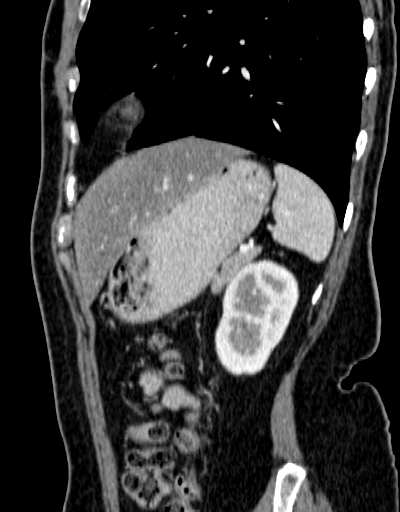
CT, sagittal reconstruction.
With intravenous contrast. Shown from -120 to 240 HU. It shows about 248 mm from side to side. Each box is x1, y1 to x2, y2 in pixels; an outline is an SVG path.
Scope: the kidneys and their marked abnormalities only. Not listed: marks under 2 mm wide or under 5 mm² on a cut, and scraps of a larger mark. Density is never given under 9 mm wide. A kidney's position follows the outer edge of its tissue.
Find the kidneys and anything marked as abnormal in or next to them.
Left kidney x1=213 y1=259 x2=301 y2=376.
The left kidney shows no marked abnormality here.